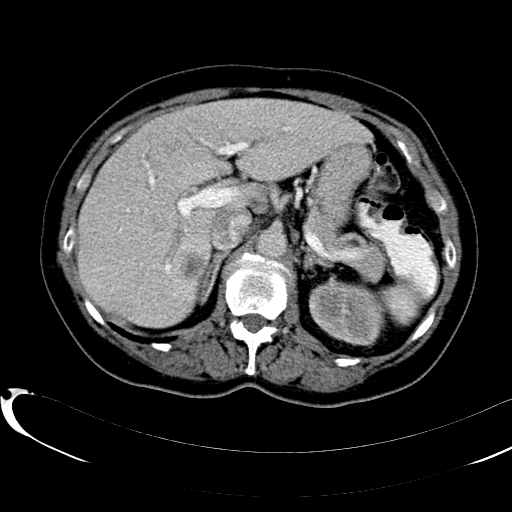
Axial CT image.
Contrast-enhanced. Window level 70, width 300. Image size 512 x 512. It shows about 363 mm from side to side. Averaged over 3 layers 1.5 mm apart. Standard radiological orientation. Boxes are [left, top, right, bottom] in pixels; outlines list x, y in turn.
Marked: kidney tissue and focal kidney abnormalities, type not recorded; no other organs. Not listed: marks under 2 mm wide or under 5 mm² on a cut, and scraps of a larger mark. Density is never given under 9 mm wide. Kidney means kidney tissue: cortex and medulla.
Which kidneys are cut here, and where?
No right kidney on this image. Left kidney [307, 277, 386, 348]; the slice crosses its upper third.
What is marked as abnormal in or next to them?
The left kidney shows no marked focal lesion here.